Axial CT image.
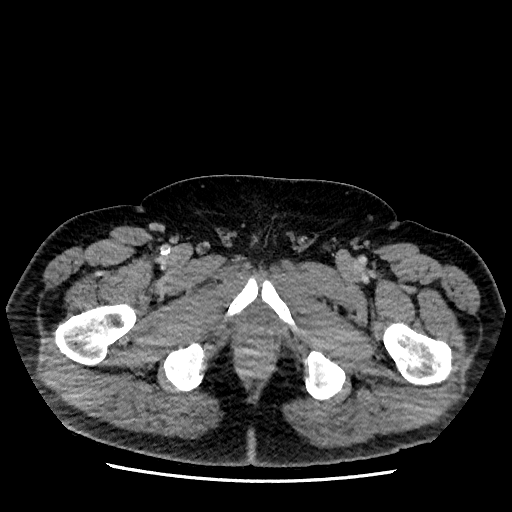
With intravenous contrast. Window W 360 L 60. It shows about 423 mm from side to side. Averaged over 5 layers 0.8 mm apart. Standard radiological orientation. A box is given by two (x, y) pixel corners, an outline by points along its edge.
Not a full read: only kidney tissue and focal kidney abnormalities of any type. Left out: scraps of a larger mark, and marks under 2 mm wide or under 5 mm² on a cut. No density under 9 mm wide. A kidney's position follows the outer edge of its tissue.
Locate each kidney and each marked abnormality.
The slice lies below the level of the kidneys, by about 18 cm; no kidney tissue is cut.